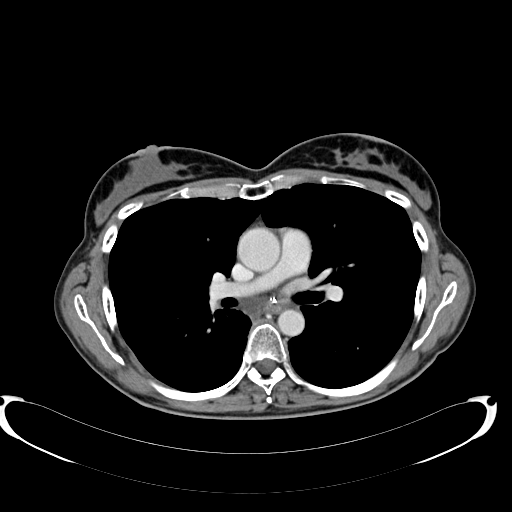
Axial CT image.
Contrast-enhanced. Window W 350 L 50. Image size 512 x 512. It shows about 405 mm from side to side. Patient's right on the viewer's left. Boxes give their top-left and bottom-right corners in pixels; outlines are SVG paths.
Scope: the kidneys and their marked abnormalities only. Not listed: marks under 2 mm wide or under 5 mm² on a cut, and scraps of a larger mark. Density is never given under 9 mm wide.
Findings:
This slice is about 15 cm above the level of the kidney and shows no kidney.